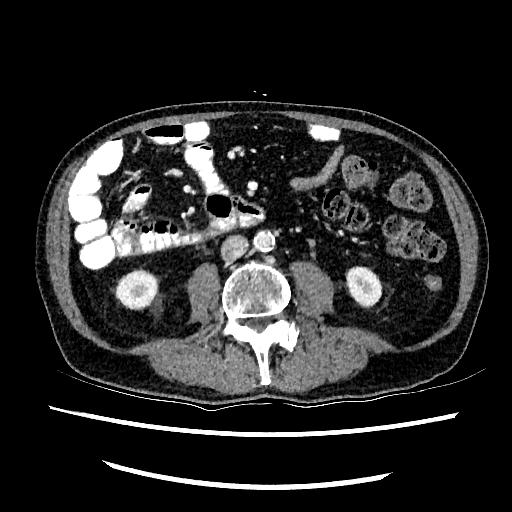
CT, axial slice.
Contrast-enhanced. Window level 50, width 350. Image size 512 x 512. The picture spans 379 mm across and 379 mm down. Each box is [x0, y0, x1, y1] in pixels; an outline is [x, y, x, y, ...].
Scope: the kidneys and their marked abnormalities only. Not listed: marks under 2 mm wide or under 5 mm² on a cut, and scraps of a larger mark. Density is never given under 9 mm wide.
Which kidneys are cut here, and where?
Right kidney tissue: [116, 268, 160, 311], at the level of its lower pole. The left renal parenchyma is at [345, 264, 383, 309]; the slice crosses its lower pole.
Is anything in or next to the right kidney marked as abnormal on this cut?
No. No focal abnormality is marked in the right kidney on this image.
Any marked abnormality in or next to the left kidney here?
No. No focal abnormality is marked in the left kidney on this image.